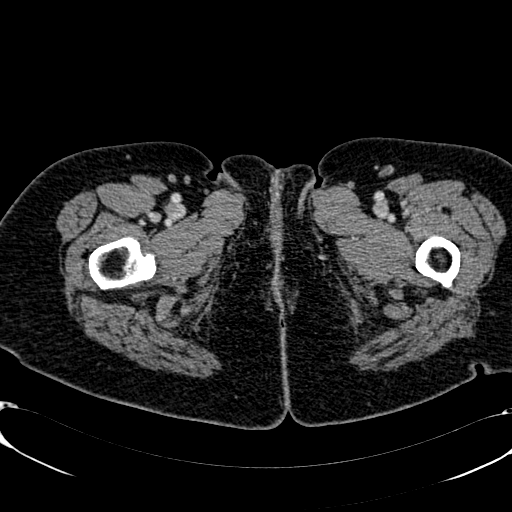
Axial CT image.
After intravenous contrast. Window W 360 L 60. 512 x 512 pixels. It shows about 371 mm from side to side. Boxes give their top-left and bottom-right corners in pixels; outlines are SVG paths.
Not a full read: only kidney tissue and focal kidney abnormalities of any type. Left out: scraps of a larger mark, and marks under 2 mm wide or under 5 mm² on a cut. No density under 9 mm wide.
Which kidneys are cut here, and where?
No kidney is on this slice, which lies about 24 cm below the level of the kidneys.
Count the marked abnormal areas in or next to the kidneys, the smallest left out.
None.